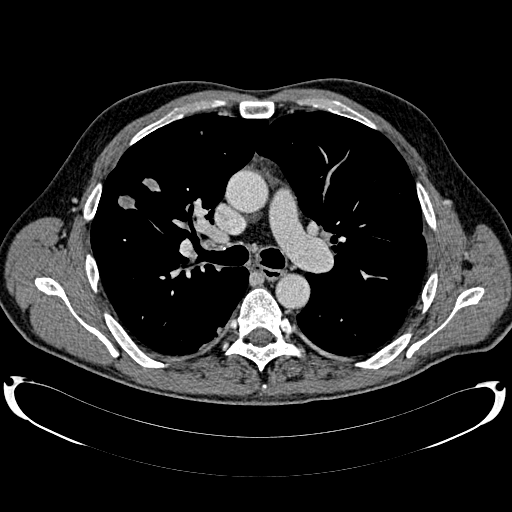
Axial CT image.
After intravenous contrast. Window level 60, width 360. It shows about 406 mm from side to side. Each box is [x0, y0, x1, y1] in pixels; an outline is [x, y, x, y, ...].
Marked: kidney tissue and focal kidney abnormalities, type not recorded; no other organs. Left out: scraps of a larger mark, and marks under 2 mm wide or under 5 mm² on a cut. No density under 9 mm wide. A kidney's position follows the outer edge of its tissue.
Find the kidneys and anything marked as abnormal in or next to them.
This slice is roughly 18 cm above the level of the kidneys and shows no kidney.